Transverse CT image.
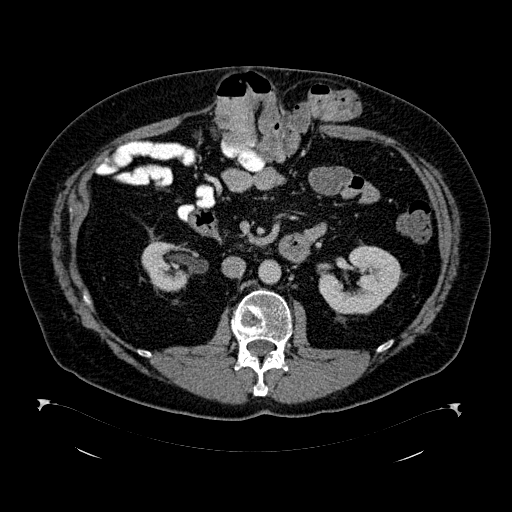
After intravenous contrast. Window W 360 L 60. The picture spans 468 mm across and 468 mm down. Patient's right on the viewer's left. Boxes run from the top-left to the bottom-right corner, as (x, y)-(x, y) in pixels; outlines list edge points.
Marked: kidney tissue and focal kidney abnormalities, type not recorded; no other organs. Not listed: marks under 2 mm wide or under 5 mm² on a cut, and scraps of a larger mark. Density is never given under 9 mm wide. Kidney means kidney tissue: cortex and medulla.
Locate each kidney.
Right kidney tissue: (141, 240)-(189, 294); the slice crosses its middle third. Left kidney (316, 244)-(402, 316), cut through its middle third.
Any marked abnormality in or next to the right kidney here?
No. The right kidney shows no marked abnormality here.
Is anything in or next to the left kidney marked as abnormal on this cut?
No. No focal abnormality is marked in the left kidney on this image.